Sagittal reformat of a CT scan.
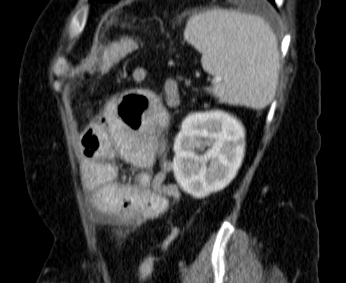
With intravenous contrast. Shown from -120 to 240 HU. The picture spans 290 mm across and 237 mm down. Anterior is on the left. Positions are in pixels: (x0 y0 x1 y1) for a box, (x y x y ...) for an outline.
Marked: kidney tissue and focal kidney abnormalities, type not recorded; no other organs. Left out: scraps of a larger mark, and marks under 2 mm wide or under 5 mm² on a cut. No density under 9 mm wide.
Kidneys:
Left kidney tissue: (170 108 247 201).
Left renal focal lesion, at (239 138 245 145); only its edge is cut here.